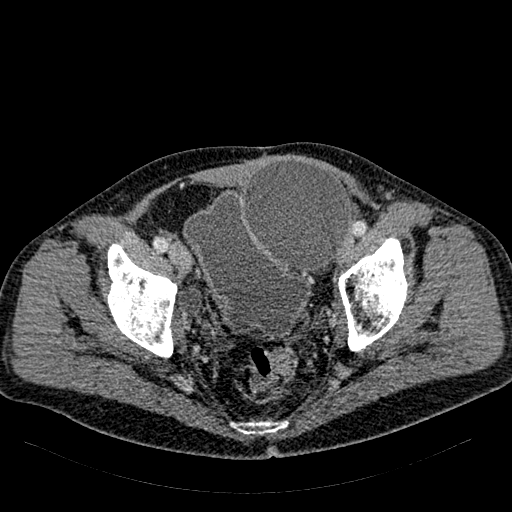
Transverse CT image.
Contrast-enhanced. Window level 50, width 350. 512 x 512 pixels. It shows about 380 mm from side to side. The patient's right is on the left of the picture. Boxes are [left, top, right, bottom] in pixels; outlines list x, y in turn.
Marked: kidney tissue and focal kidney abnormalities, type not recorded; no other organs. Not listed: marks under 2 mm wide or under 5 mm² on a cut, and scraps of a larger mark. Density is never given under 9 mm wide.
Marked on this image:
No kidney is on this slice, which lies roughly 13 cm below the level of the kidneys.